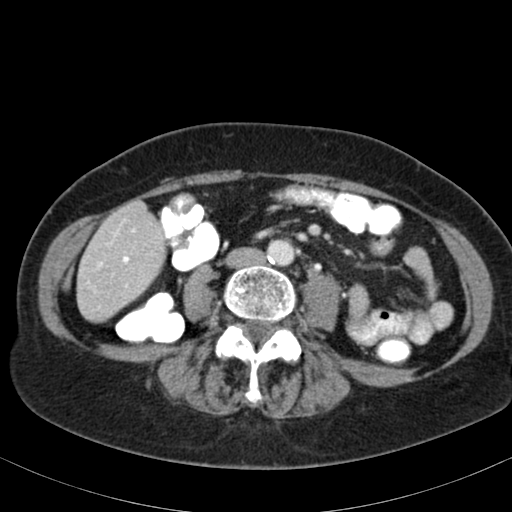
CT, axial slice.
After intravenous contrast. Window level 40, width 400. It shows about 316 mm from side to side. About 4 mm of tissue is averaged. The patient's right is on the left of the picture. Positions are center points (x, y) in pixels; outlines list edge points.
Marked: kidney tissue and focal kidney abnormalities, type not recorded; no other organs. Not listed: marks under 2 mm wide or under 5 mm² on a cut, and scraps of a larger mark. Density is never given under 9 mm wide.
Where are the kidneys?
This slice is about 3 cm below the level of the kidneys and shows no kidney.
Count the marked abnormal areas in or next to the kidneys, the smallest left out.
None.